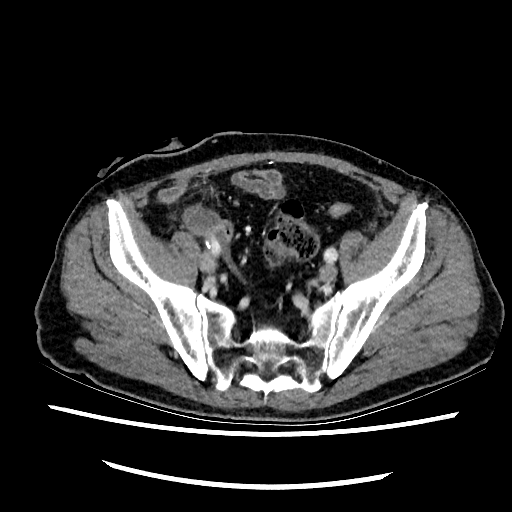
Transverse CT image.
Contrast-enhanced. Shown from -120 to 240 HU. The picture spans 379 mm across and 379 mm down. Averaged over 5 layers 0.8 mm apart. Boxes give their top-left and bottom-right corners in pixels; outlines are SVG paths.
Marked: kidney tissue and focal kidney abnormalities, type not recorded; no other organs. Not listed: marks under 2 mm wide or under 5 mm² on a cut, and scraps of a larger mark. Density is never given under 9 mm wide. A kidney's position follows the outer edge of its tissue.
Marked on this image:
No kidney is on this slice, which lies roughly 11 cm below the level of the kidneys.